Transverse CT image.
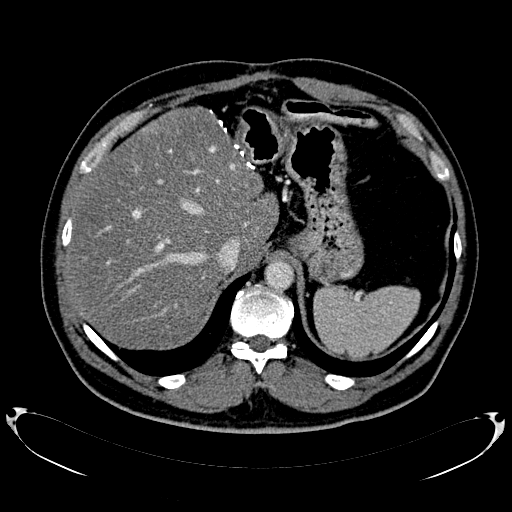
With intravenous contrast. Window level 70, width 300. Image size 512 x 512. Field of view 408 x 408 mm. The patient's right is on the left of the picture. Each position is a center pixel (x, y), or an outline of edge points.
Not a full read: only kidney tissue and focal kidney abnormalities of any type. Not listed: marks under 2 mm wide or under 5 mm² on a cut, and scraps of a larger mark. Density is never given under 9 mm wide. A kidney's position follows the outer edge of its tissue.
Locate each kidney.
This slice is roughly 5 cm above the level of the kidneys and shows no kidney.
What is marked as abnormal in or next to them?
None.